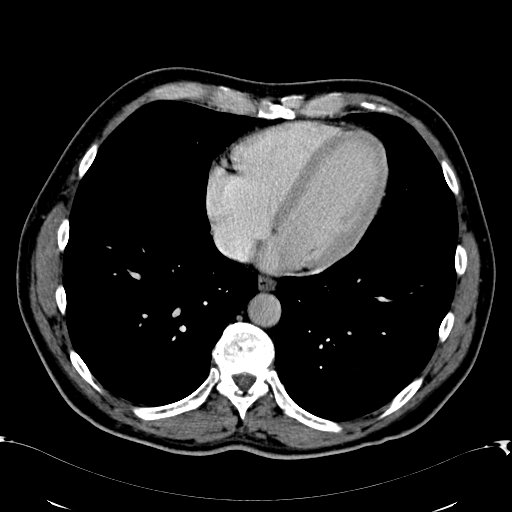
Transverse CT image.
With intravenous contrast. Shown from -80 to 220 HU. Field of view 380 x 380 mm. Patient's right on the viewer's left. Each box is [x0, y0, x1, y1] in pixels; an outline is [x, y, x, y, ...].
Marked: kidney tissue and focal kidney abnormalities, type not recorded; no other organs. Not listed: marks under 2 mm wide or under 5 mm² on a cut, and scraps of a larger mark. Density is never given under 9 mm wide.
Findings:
The slice lies above the level of the kidneys, by about 6 cm; no kidney tissue is cut.